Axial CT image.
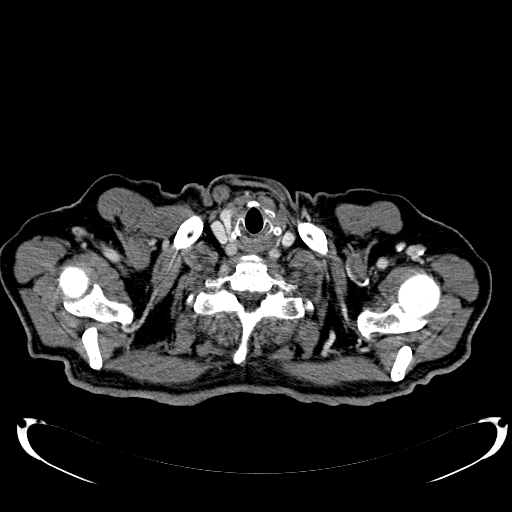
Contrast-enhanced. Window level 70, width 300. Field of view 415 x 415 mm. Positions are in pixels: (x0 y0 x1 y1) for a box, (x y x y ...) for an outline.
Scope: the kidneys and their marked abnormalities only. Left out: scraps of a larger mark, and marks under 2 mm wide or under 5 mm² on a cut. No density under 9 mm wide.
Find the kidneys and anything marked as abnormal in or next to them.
No kidney is on this slice, which lies roughly 31 cm above the level of the kidneys.